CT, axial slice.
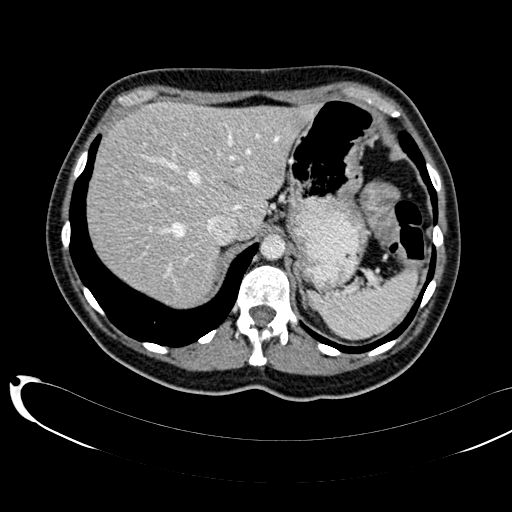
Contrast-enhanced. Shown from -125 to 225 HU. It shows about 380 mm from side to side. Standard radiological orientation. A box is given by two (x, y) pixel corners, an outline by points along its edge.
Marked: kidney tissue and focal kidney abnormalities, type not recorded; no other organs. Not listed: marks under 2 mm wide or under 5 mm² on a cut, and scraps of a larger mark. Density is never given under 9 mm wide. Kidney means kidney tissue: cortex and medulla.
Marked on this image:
This slice is less than 3 cm above the level of the kidneys and shows no kidney.